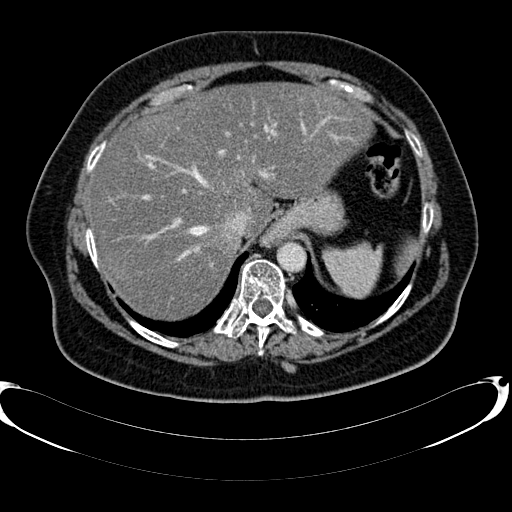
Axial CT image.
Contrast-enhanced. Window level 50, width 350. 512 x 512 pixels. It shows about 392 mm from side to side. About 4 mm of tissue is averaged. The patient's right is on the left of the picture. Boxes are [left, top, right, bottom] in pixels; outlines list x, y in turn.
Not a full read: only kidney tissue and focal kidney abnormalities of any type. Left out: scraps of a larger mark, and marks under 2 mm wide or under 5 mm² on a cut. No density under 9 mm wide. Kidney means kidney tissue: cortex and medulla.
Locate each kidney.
The slice lies above the level of the kidneys, by roughly 3 cm; no kidney tissue is cut.
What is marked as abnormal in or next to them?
None.